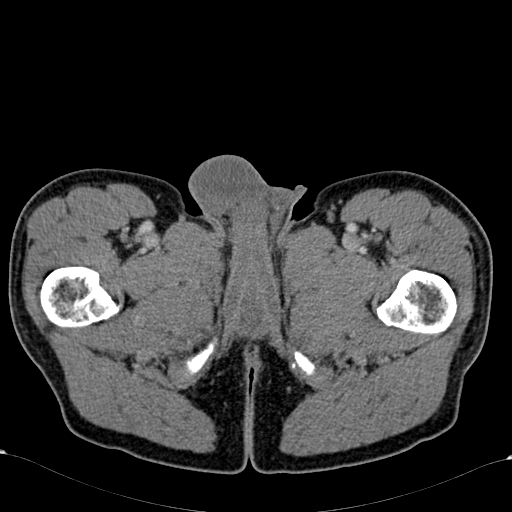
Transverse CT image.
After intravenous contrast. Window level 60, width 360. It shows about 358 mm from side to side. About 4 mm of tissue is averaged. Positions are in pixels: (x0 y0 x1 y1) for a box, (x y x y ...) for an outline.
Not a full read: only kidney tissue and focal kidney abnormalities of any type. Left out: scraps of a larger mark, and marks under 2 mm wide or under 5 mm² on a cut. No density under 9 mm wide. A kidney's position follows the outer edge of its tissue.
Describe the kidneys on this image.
No kidney is on this slice, which lies roughly 24 cm below the level of the kidney.